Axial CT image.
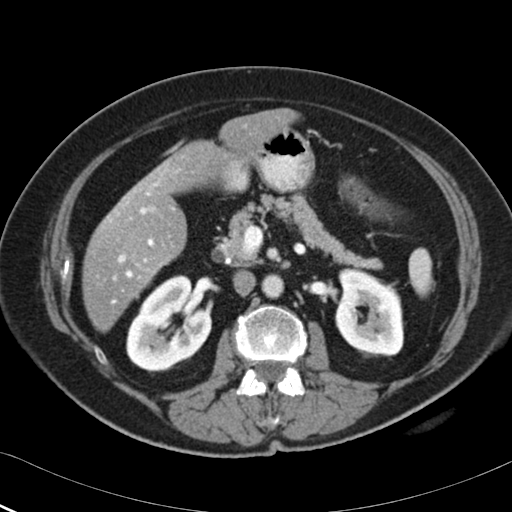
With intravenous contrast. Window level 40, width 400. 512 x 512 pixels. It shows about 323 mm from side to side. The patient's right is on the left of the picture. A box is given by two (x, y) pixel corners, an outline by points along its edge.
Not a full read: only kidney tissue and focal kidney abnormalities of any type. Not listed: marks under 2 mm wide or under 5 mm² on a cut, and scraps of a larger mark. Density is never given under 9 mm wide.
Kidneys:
Right kidney tissue: outline (180, 276) (187, 277) (190, 280) (191, 293) (190, 291) (186, 301) (181, 307) (181, 310) (178, 313) (174, 313) (172, 315) (169, 320) (169, 326) (159, 327) (157, 330) (158, 333) (162, 334) (167, 339) (171, 340) (176, 332) (183, 328) (186, 318) (189, 318) (200, 310) (207, 312) (210, 315) (212, 328) (199, 349) (190, 357) (173, 364) (166, 370) (152, 371) (147, 368) (143, 368) (136, 364) (127, 352) (127, 339) (129, 336) (132, 323) (140, 315) (145, 301) (156, 289) (167, 280). Left kidney tissue: outline (346, 270) (364, 273) (372, 277) (383, 286) (390, 288) (396, 294) (402, 313) (403, 329) (403, 345) (397, 353) (393, 355) (385, 355) (384, 353) (363, 351) (361, 349) (354, 347) (345, 339) (338, 326) (337, 311) (345, 292) (340, 275).
No abnormality is recorded in either kidney on this cut.